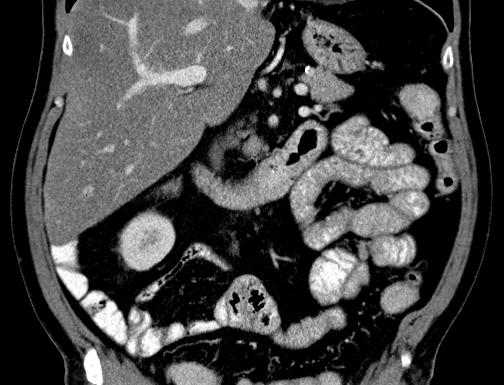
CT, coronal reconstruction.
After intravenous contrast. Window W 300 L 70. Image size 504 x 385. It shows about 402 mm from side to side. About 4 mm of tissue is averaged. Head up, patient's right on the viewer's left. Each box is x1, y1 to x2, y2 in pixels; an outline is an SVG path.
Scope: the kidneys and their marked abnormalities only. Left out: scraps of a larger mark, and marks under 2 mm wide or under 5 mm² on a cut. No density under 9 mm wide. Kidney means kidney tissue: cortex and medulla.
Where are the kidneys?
The right renal parenchyma is at x1=118 y1=210 x2=177 y2=273. No left kidney on this image.
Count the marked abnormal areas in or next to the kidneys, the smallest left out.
None.
The right kidney shows no marked focal lesion here.